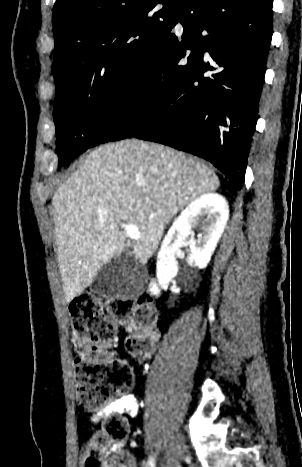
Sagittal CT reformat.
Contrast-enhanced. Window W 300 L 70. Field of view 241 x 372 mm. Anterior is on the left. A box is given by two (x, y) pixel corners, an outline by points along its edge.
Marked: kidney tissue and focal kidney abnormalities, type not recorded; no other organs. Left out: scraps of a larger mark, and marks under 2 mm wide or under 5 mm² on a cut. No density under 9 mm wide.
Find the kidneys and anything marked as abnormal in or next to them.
The right renal parenchyma is at (154, 191)-(231, 292).
No focal abnormality is marked in the right kidney on this image.